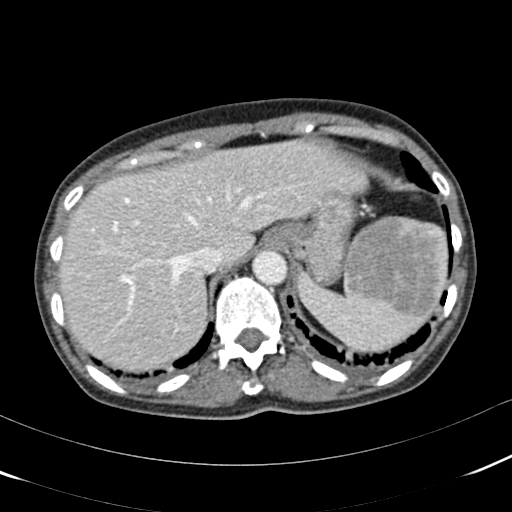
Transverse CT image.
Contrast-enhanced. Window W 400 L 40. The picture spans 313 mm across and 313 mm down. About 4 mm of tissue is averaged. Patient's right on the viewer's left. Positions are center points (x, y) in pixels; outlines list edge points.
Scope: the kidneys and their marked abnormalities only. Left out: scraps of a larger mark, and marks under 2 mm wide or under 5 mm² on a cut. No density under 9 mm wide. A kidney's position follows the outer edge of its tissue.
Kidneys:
No kidney is on this slice, which lies less than 3 cm above the level of the kidneys.